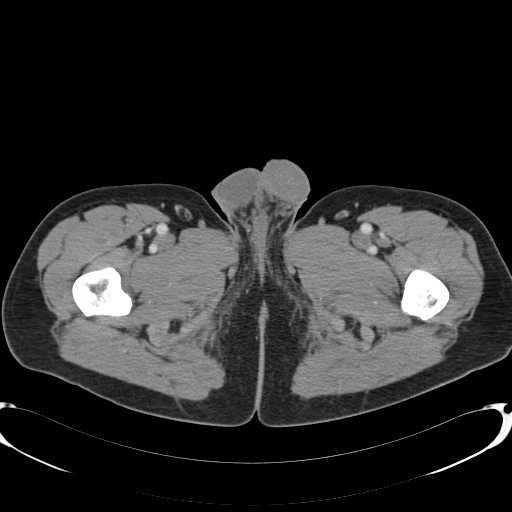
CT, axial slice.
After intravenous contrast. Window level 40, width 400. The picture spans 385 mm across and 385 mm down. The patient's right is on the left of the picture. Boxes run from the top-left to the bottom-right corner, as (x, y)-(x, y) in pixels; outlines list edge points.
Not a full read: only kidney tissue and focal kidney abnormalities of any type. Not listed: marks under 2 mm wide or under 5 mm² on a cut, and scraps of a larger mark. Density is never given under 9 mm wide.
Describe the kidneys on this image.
The slice lies below the level of the kidneys, by roughly 23 cm; no kidney tissue is cut.